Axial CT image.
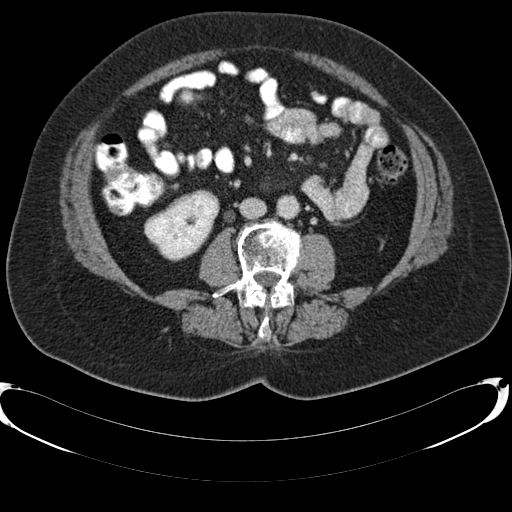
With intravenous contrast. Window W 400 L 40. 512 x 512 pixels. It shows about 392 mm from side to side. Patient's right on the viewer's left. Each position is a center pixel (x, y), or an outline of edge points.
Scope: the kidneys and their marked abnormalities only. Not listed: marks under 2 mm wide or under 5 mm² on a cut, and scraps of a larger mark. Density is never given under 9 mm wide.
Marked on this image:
Right kidney tissue: outline (201, 190) (209, 191) (216, 196) (218, 201) (217, 215) (213, 220) (210, 232) (200, 247) (188, 256) (180, 260) (173, 260) (162, 254) (158, 247) (151, 240) (149, 240) (146, 234) (146, 221) (148, 222) (152, 218) (165, 212) (171, 205) (182, 197); the slice crosses its lower third. No left kidney on this image.